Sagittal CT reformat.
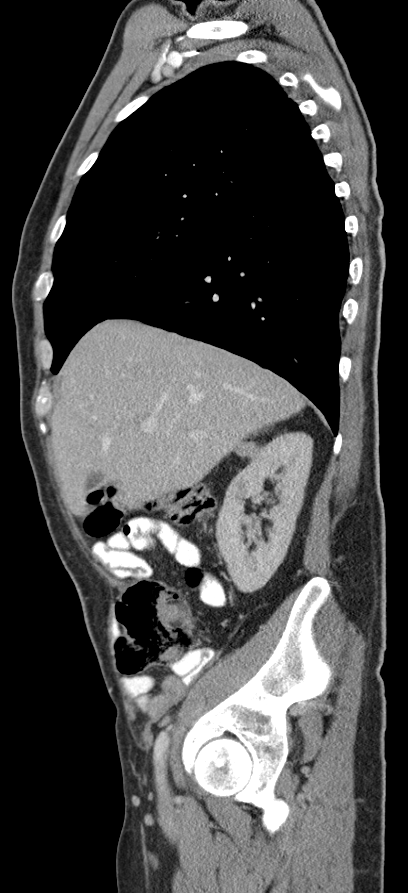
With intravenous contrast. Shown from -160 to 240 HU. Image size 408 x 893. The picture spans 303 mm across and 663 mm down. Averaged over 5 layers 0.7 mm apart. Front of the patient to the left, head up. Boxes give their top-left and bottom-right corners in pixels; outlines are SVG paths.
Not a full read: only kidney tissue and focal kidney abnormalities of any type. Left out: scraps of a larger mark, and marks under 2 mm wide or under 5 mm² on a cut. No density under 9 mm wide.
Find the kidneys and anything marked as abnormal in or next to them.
Right kidney x1=215 y1=431 x2=315 y2=594.
No lesion is recorded in the right kidney on this cut.